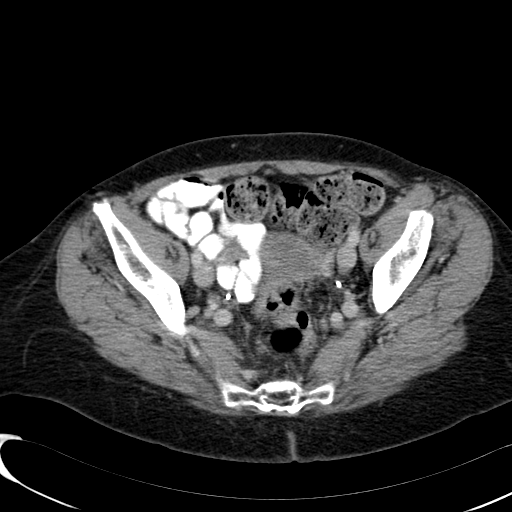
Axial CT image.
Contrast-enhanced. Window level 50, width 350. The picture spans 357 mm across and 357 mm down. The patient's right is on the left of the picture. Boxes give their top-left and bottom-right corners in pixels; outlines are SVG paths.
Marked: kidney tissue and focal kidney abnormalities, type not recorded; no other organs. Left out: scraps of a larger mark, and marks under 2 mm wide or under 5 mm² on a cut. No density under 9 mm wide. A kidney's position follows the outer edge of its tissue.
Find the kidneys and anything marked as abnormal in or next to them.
The slice lies below the level of the kidneys, by roughly 12 cm; no kidney tissue is cut.